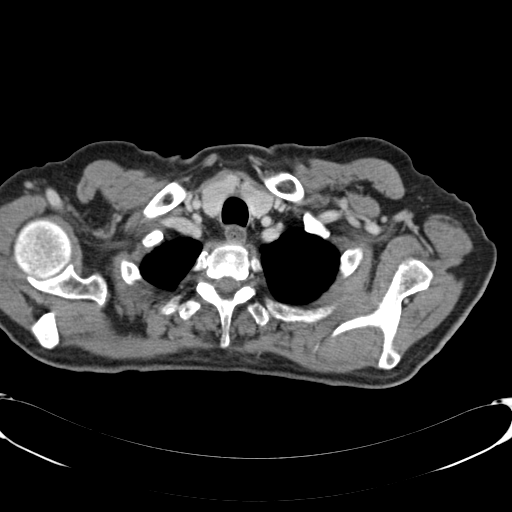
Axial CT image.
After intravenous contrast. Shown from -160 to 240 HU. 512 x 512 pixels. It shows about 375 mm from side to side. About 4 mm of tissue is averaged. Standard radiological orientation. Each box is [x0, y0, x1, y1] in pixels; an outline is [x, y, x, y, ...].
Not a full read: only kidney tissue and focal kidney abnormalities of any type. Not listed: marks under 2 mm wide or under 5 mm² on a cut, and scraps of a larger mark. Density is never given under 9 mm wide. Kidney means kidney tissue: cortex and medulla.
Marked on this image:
No kidney is on this slice, which lies roughly 26 cm above the level of the kidneys.